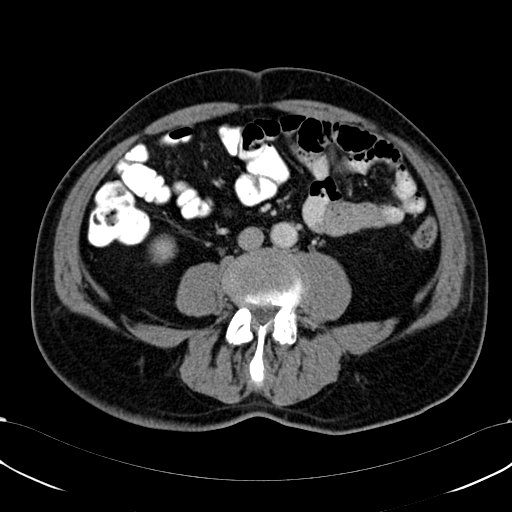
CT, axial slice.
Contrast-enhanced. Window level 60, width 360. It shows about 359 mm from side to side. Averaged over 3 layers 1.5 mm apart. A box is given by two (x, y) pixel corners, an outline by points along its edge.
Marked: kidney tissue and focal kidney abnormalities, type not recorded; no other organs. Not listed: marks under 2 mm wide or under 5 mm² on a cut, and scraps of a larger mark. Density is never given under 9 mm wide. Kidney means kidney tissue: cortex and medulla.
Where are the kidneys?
The right renal parenchyma is at (148, 233)-(177, 264), at the level of its lower pole. This cut lies at the very end of the left kidney.
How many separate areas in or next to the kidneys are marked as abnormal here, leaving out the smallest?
None.
The right kidney shows no marked focal abnormality here.